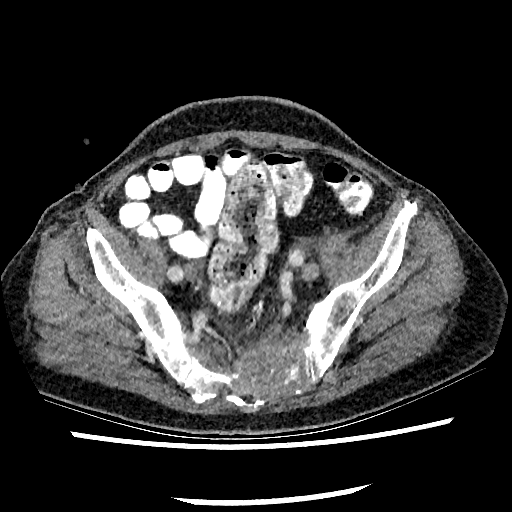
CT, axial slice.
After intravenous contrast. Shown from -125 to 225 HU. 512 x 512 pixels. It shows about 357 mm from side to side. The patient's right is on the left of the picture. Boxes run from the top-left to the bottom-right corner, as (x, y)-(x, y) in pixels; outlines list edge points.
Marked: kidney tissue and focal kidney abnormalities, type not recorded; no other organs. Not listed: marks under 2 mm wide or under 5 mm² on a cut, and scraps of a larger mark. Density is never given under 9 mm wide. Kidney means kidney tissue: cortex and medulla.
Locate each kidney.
No kidney is on this slice, which lies roughly 6 cm below the level of the kidneys.
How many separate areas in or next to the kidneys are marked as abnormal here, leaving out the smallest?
None.